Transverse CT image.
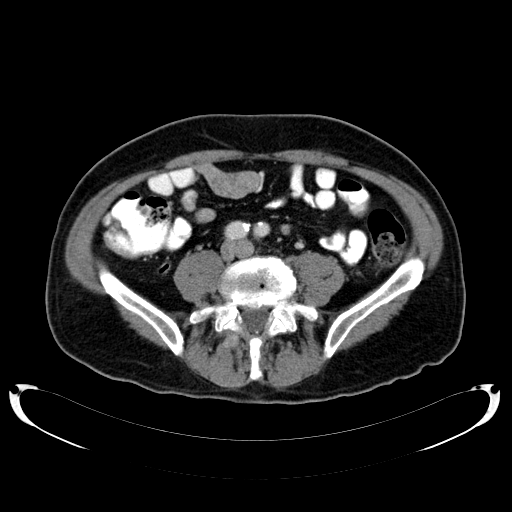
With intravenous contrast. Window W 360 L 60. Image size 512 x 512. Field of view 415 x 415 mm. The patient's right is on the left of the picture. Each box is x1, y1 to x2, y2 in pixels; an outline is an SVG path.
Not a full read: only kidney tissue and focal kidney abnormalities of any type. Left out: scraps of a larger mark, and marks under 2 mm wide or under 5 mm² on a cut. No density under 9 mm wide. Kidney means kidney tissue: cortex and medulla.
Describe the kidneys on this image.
The slice lies below the level of the kidneys, by roughly 4 cm; no kidney tissue is cut.